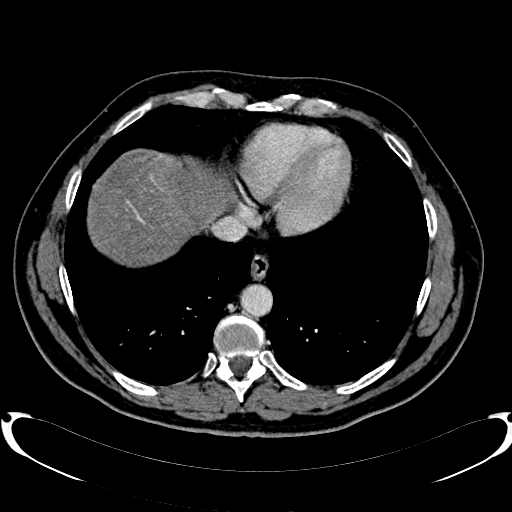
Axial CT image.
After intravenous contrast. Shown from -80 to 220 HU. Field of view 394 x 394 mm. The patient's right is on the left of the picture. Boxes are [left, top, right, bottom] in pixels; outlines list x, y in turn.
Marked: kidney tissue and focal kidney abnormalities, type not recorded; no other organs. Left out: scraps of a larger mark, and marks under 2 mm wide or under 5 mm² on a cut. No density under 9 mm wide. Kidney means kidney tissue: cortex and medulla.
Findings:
This slice is roughly 7 cm above the level of the kidneys and shows no kidney.